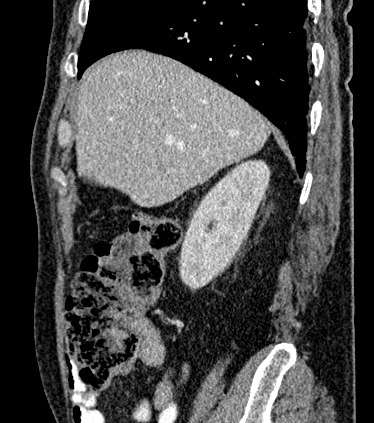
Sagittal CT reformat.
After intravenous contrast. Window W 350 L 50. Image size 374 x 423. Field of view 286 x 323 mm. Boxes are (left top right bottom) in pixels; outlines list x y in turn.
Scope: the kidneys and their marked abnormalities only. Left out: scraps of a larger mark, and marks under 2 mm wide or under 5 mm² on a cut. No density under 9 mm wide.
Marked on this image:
Right kidney tissue: (177 158 273 292).
No focal abnormality is recorded in the right kidney on this cut.